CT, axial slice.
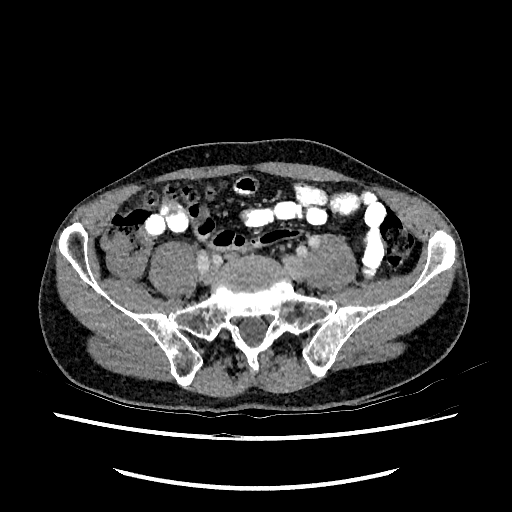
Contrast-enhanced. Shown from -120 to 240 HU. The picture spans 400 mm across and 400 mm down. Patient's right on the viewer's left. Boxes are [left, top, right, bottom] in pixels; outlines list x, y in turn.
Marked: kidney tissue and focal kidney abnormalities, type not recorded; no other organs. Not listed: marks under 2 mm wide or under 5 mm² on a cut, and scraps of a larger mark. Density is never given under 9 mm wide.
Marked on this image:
This slice is about 8 cm below the level of the kidneys and shows no kidney.